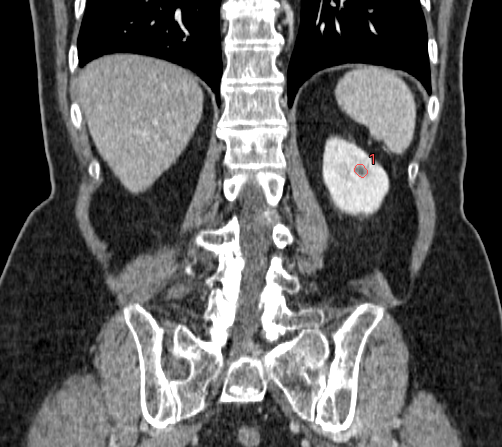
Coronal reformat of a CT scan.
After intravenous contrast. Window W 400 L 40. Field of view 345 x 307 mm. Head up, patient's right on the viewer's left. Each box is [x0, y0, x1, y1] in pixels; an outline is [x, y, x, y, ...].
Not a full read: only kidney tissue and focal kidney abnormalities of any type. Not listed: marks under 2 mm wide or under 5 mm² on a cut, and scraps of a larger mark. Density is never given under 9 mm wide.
No right kidney on this image. Left kidney [321, 138, 389, 216].
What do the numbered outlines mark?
1. The left kidney has a focal abnormality of 0.8 x 0.6 cm.